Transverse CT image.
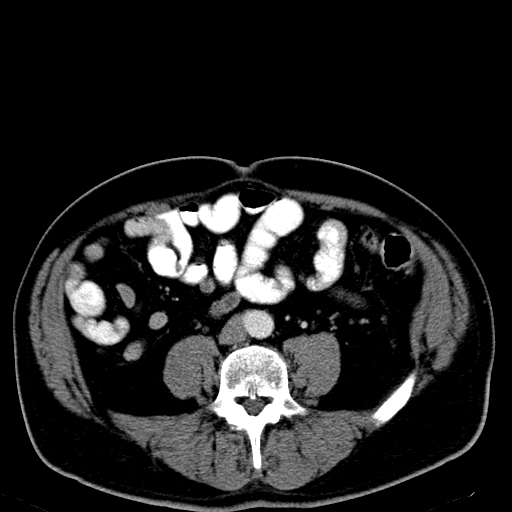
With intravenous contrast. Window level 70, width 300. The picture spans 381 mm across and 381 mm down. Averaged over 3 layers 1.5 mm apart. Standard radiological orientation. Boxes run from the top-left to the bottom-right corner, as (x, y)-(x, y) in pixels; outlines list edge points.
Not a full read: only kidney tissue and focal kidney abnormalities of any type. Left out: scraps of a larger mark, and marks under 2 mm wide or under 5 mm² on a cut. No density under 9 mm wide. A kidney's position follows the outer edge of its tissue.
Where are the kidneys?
The slice lies below the level of the kidneys, by about 4 cm; no kidney tissue is cut.
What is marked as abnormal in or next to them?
None.